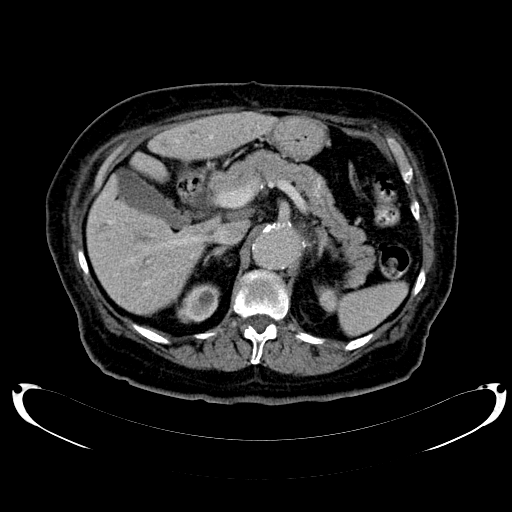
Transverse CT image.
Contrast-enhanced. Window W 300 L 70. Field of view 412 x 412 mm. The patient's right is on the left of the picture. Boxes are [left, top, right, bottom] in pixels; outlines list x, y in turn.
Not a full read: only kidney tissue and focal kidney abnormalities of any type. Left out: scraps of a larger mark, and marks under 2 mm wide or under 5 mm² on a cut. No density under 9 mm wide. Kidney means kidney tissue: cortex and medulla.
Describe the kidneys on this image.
The right renal parenchyma is at [176, 283, 222, 324]; the slice crosses its upper third. Left kidney [314, 283, 339, 315]; the slice crosses its upper third.
Focal abnormality of the right kidney, 14 by 13 mm, at [197, 290, 215, 308]; average density 30 HU, lower than the kidney tissue beside it (about 95 HU).
No focal abnormality is recorded in the left kidney on this cut.